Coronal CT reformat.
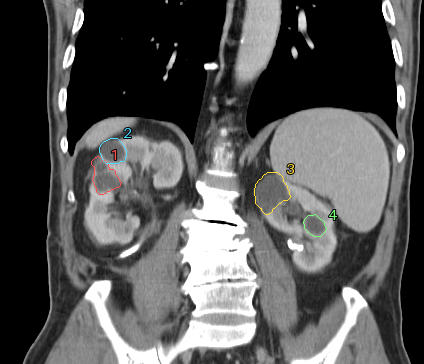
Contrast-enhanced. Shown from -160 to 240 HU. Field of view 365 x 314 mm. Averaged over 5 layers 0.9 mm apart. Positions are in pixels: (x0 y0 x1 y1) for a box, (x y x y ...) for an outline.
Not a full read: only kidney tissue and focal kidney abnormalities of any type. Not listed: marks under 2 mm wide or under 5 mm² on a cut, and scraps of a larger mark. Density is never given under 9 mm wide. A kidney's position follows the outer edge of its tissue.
Right kidney tissue: in two parts, outline (92 166 96 166 96 176 94 180 100 193 105 192 111 188 117 187 114 198 108 208 111 214 111 218 119 221 124 221 126 215 131 214 133 216 136 216 139 220 139 225 132 239 126 244 101 244 91 234 88 229 88 225 84 220 85 208 90 197 89 185 91 183 92 177) and outline (138 135 149 136 156 141 169 140 176 145 182 155 184 169 181 178 174 186 170 188 158 187 155 182 155 176 159 172 154 167 152 167 148 171 143 170 140 168 139 163 135 160 132 160 128 163 132 172 127 182 119 186 120 183 114 175 114 172 109 171 105 163 101 162 101 160 97 158 97 155 102 153 104 159 108 162 118 162 120 160 123 160 125 156 125 152 119 139 125 136). Left kidney tissue: outline (282 178 302 188 305 188 313 195 315 195 326 207 330 207 334 212 334 224 338 246 332 261 326 268 318 273 303 272 296 269 293 265 293 251 304 250 306 256 309 259 312 257 311 248 308 244 305 243 305 237 297 233 291 233 272 228 261 218 259 207 262 207 263 210 266 213 267 213 271 210 272 207 274 207 283 199 289 197 286 188 282 182).
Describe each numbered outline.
1. The right kidney has an abnormality of 30 x 22 mm, lateral part, average density 15 HU, lower than the kidney tissue beside it (about 110 HU).
2. Abnormality of the right kidney, 22 x 21 mm, mean about 10 HU, close to water in density, lower than the kidney tissue beside it (about 90 HU).
3. 35 x 29 mm abnormality of the left kidney, medial upper pole, about 5 HU inside, close to water in density.
4. Abnormality of the left kidney, lateral part, 18 x 15 mm, average density 5 HU, close to water in density.
Marked but not outlined on the picture:
Abnormality of the right kidney, at (82 220 105 248); only its edge is cut here.
Abnormality of the right kidney, at (124 227 130 234); smaller than 5 mm in this plane.
6 x 4 mm abnormality of the right kidney, at (148 144 154 152).